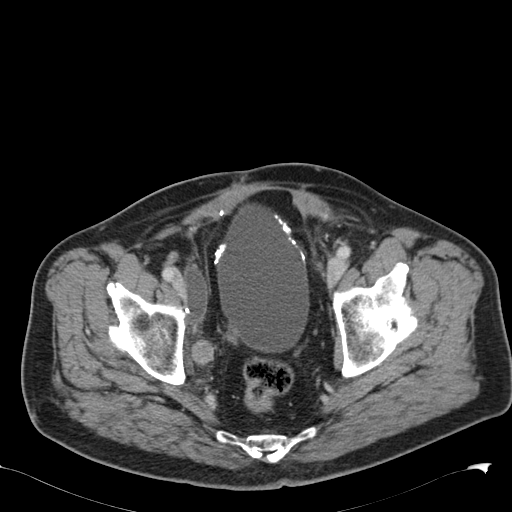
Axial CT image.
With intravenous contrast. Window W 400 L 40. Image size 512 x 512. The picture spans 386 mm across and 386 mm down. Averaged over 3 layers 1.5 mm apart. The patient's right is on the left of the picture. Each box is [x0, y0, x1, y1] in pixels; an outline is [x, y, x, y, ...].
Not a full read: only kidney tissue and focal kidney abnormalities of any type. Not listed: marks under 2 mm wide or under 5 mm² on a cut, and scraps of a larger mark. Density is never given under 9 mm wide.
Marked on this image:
The slice lies below the level of the kidney, by about 11 cm; no kidney tissue is cut.